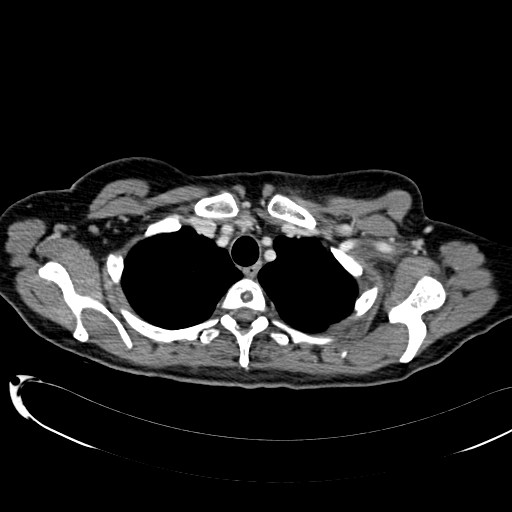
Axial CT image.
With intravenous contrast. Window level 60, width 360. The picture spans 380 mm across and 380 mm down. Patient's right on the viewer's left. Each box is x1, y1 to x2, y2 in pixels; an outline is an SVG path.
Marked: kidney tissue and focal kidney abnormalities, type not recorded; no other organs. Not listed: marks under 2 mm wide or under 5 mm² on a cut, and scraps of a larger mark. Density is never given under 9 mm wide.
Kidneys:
No kidney is on this slice, which lies roughly 22 cm above the level of the kidneys.